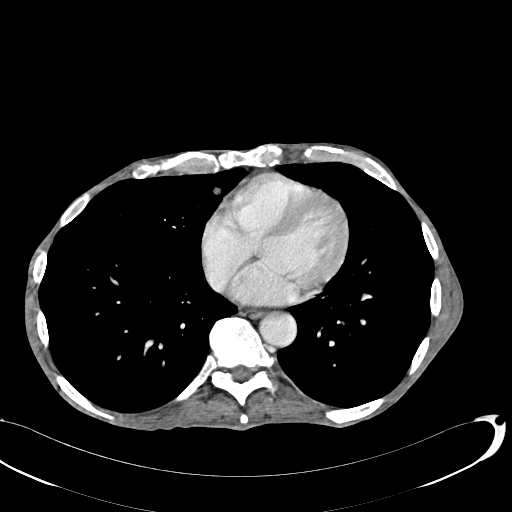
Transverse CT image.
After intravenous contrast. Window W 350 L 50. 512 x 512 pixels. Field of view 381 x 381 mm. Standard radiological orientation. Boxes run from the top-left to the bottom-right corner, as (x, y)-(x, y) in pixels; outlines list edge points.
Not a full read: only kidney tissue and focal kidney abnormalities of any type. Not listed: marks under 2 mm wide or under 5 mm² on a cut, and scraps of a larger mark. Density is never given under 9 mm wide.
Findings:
No kidney is on this slice, which lies about 14 cm above the level of the kidney.